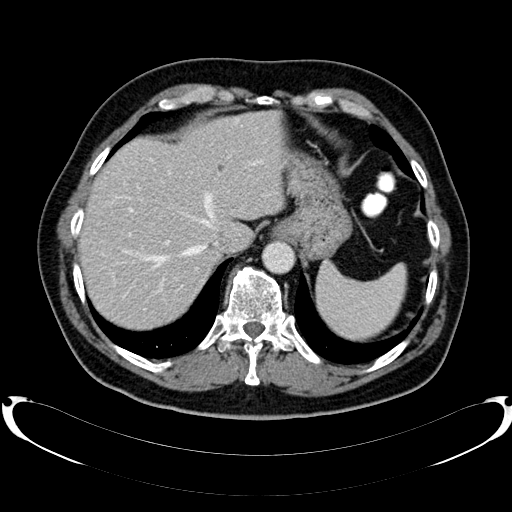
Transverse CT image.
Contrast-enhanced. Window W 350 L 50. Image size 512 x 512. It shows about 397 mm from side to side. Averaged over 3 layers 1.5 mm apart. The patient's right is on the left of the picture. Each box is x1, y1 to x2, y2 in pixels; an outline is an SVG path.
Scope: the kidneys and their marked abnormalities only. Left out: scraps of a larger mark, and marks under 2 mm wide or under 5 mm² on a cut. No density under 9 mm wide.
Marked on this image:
No kidney is on this slice, which lies about 5 cm above the level of the kidneys.